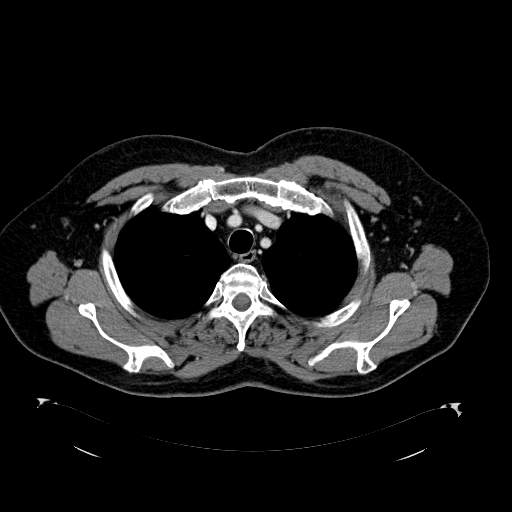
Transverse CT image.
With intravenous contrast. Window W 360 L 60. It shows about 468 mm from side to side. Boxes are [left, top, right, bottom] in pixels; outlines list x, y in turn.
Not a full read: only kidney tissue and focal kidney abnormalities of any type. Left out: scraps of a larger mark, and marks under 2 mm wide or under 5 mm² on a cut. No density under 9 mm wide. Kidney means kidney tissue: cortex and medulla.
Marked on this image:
No kidney is on this slice, which lies about 22 cm above the level of the kidneys.